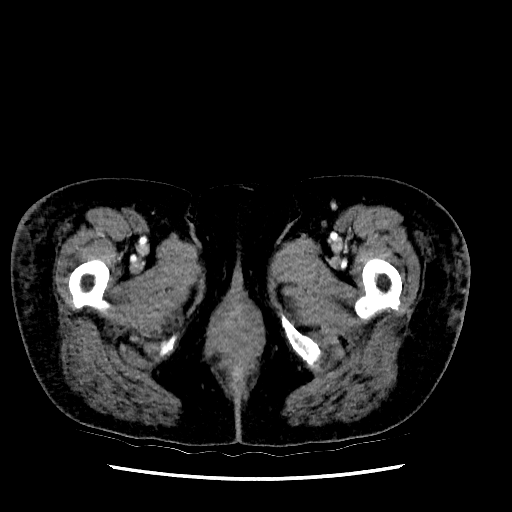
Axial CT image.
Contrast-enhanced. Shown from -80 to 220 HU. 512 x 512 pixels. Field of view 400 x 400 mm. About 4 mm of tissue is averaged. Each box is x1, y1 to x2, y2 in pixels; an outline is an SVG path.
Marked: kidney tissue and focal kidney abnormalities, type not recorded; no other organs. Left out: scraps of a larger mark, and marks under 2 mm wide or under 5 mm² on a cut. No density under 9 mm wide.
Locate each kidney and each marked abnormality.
The slice lies below the level of the kidneys, by roughly 20 cm; no kidney tissue is cut.